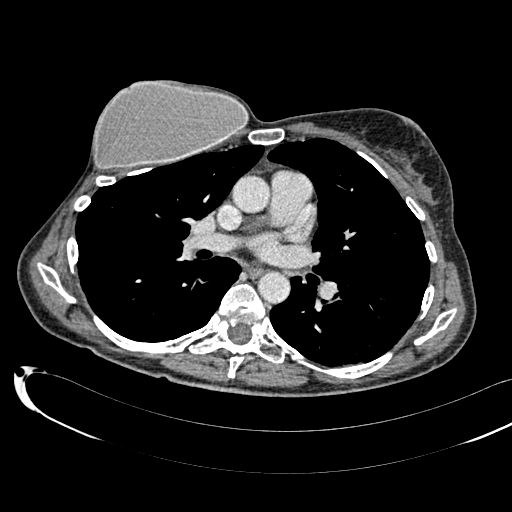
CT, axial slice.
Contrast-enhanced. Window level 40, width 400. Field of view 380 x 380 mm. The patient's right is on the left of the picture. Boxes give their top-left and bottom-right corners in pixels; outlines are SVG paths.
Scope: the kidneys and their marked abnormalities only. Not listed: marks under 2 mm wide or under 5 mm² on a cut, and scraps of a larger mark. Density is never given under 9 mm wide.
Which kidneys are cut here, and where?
This slice is about 12 cm above the level of the kidneys and shows no kidney.
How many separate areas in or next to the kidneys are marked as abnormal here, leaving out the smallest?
None.